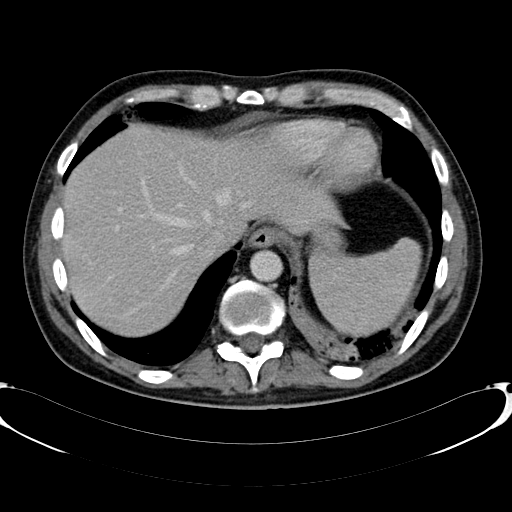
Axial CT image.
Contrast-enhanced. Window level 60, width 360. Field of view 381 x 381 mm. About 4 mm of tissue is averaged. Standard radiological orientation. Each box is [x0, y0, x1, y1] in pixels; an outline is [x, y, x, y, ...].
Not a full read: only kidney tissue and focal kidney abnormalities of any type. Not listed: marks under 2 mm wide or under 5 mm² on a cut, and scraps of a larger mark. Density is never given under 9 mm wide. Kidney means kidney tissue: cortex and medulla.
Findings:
The slice lies above the level of the kidneys, by about 3 cm; no kidney tissue is cut.